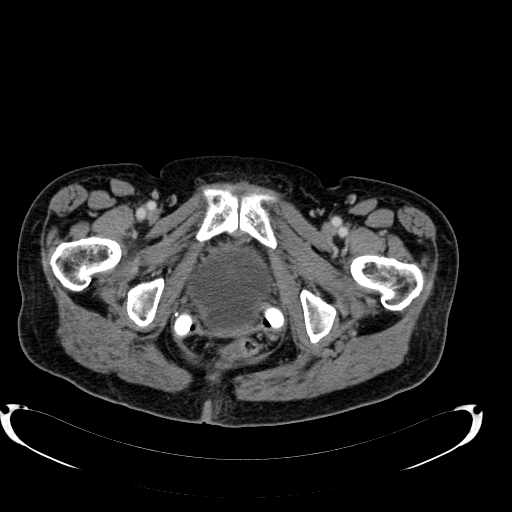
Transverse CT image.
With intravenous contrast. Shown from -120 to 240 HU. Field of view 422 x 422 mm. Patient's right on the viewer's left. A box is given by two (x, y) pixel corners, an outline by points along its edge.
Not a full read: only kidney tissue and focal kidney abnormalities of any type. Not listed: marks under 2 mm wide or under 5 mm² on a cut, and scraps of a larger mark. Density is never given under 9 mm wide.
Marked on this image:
This slice is about 21 cm below the level of the kidneys and shows no kidney.